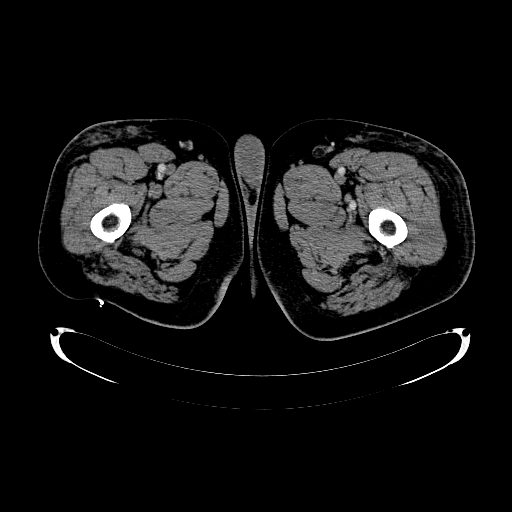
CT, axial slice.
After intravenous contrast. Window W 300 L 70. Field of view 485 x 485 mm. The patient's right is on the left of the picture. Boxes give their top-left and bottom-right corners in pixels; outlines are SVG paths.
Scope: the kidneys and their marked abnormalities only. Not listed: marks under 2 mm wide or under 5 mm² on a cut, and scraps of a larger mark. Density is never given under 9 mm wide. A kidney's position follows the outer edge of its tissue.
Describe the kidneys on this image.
The slice lies below the level of the kidneys, by roughly 26 cm; no kidney tissue is cut.